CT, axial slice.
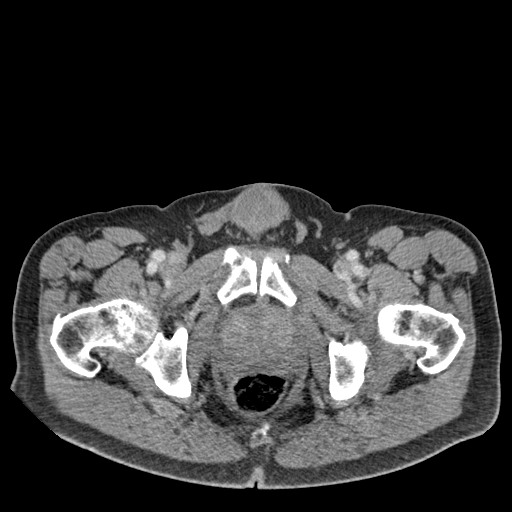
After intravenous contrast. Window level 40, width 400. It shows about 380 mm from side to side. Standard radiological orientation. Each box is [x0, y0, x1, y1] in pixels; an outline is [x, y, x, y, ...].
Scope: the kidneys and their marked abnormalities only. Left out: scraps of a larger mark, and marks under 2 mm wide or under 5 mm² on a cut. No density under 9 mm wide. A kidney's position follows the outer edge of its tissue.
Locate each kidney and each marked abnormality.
This slice is roughly 18 cm below the level of the kidney and shows no kidney.